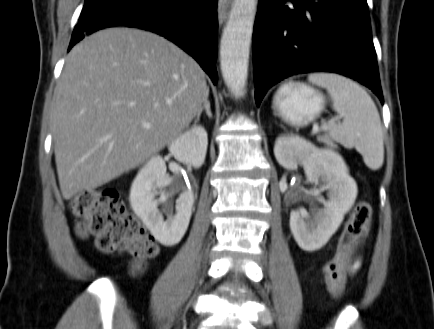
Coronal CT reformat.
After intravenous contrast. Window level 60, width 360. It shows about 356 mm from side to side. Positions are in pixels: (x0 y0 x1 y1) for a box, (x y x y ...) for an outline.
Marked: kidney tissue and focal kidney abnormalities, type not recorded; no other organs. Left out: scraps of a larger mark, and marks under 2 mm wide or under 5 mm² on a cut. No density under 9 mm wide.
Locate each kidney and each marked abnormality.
Right kidney tissue: in two parts, outline (156 157 161 157 165 162 168 175 164 187 158 192 155 198 163 216 163 219 165 221 167 221 169 219 174 210 176 209 178 200 183 193 191 193 194 197 193 205 191 208 191 217 184 235 177 245 162 245 139 219 130 204 130 190 137 174 143 165) and outline (194 127 201 127 204 129 208 137 206 155 201 165 198 167 193 167 186 163 183 163 170 155 169 148 169 145 181 134). Left kidney tissue: outline (281 136 297 136 303 138 317 148 327 149 336 152 344 160 347 165 348 171 357 184 358 193 351 209 346 214 339 228 328 243 322 249 316 252 306 252 297 244 290 228 290 212 299 212 304 216 305 219 310 221 314 219 316 217 315 213 319 208 322 207 322 203 320 199 324 201 327 200 329 197 329 194 325 190 323 190 319 193 312 192 314 188 318 187 308 183 305 168 303 165 299 165 297 168 286 169 278 163 274 155 274 146 278 138).
No lesion is recorded in either kidney on this cut.